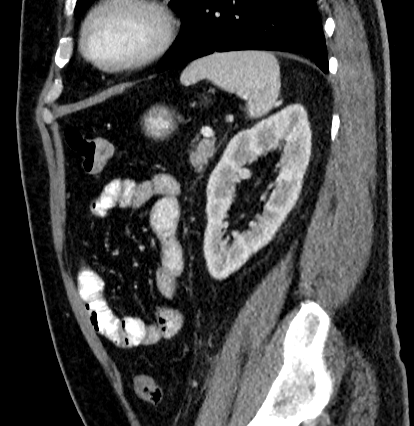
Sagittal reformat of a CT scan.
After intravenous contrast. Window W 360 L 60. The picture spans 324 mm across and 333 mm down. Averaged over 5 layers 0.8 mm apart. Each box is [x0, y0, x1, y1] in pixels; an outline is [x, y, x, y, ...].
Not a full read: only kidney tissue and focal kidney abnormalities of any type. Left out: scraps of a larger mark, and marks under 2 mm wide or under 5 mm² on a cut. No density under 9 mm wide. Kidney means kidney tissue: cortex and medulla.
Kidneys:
The left renal parenchyma is at [203, 103, 313, 281].
No focal abnormality is marked in the left kidney on this image.